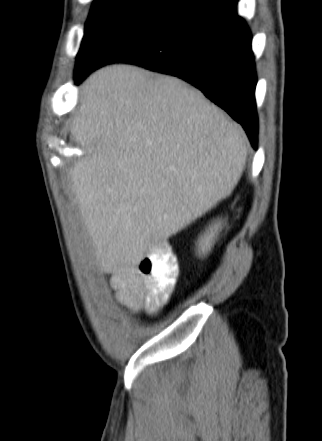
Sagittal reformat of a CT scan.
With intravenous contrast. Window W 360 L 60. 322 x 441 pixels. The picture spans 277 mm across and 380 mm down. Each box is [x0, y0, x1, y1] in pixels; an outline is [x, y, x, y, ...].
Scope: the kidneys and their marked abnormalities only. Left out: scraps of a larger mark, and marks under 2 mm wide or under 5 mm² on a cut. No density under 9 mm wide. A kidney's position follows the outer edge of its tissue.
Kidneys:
Right kidney tissue: [197, 221, 221, 256].
No focal abnormality is marked in the right kidney on this image.